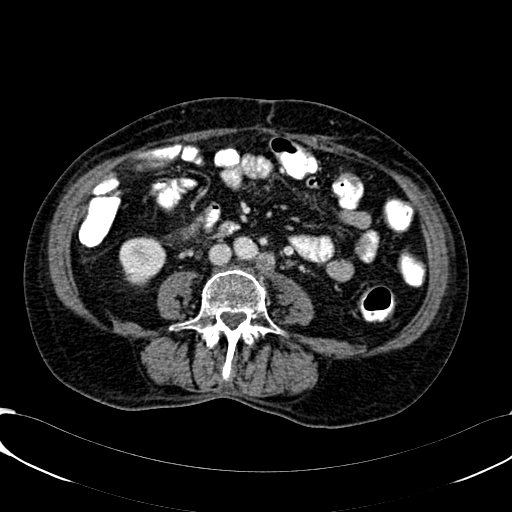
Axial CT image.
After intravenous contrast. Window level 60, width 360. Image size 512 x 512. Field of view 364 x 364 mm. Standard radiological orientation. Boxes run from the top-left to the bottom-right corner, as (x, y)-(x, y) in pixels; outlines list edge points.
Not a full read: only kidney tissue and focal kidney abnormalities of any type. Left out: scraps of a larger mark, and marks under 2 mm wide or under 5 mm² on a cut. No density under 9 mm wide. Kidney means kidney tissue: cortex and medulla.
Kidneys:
Right kidney (119, 237)-(167, 284); the slice crosses its lower pole. No left kidney on this image.
No focal abnormality is marked in the right kidney on this image.